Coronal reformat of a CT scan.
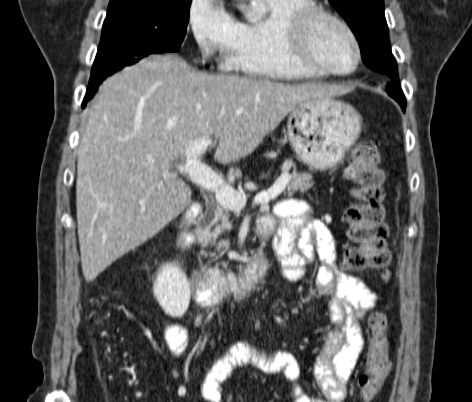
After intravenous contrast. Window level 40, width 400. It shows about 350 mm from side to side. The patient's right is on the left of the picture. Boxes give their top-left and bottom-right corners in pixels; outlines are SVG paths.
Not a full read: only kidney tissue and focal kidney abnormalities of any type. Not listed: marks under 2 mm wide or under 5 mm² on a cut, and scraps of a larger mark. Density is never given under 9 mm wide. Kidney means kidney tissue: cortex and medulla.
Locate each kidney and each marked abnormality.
The right renal parenchyma is at x1=152 y1=265 x2=192 y2=317. The left kidney is not seen on this cut.
The right kidney shows no marked focal lesion here.